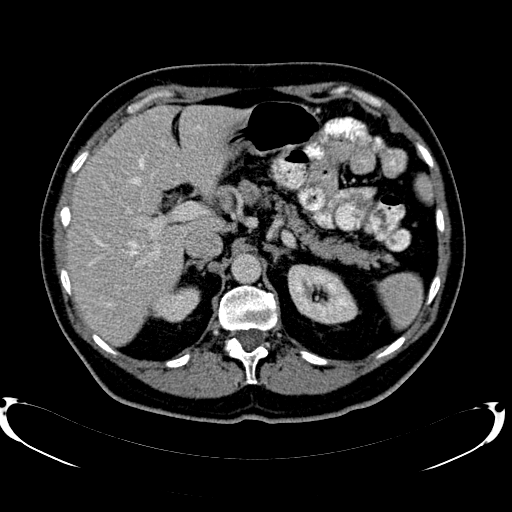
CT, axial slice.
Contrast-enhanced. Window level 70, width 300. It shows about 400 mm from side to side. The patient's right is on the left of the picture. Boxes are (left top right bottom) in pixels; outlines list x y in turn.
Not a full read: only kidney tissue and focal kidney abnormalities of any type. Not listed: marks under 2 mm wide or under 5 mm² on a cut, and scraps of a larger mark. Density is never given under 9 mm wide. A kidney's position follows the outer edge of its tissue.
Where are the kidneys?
Right kidney tissue: (153 286 202 322); the slice crosses its upper third. The left renal parenchyma is at (286 263 358 327); the slice crosses its upper third.
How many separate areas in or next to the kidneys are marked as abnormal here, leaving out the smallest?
None.
No focal abnormality is marked in either kidney on this image.